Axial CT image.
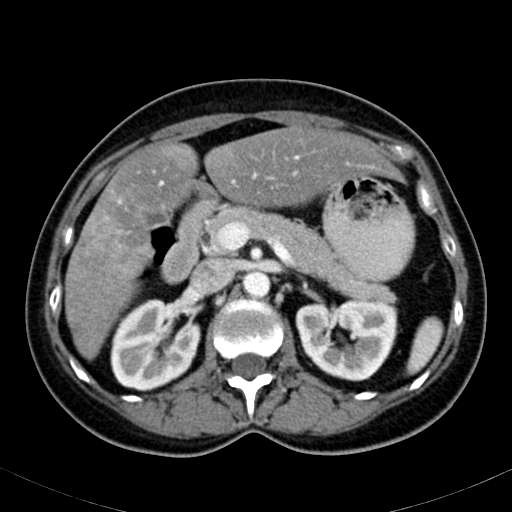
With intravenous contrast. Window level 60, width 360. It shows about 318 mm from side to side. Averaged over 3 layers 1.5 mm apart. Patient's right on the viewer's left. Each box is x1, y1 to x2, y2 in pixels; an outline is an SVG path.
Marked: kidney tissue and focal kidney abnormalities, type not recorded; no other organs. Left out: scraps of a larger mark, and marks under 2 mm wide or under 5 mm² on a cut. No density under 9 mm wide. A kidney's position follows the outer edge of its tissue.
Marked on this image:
The right renal parenchyma is at x1=110 y1=299 x2=201 y2=392; the slice crosses its interpolar region. The left renal parenchyma is at x1=294 y1=299 x2=397 y2=382.
No focal abnormality is marked in either kidney on this image.